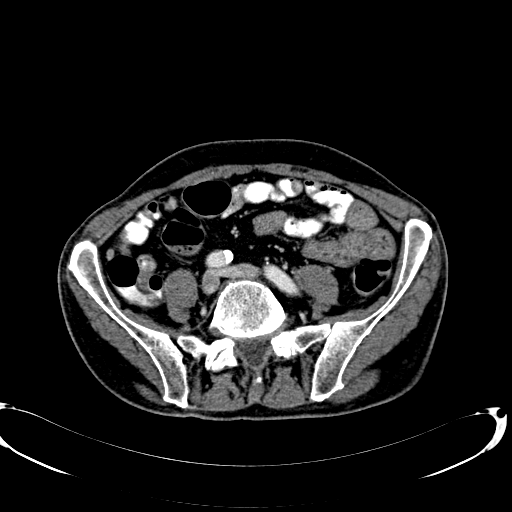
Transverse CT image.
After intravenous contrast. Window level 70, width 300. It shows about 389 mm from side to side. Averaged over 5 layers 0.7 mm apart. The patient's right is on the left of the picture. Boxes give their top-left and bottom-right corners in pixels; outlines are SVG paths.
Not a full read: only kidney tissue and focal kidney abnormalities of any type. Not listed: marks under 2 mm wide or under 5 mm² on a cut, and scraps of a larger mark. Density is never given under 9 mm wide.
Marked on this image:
This slice is about 6 cm below the level of the kidney and shows no kidney.